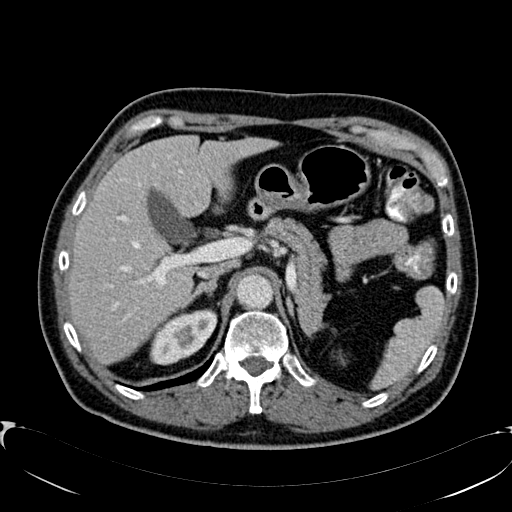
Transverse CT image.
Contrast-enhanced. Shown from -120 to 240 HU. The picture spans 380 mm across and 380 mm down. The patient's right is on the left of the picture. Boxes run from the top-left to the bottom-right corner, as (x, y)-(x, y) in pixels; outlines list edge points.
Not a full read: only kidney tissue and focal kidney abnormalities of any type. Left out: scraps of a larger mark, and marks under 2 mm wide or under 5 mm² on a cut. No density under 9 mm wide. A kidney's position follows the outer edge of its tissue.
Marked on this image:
Right kidney tissue: outline (202, 311) (212, 312) (215, 314) (217, 318) (216, 326) (212, 334) (204, 344) (196, 352) (187, 357) (179, 359) (175, 362) (176, 363) (166, 365) (159, 364) (154, 361) (152, 356) (153, 345) (159, 332) (171, 321) (180, 316) (191, 315); the slice crosses its upper pole. The left kidney is not seen on this cut.
No focal abnormality is marked in the right kidney on this image.